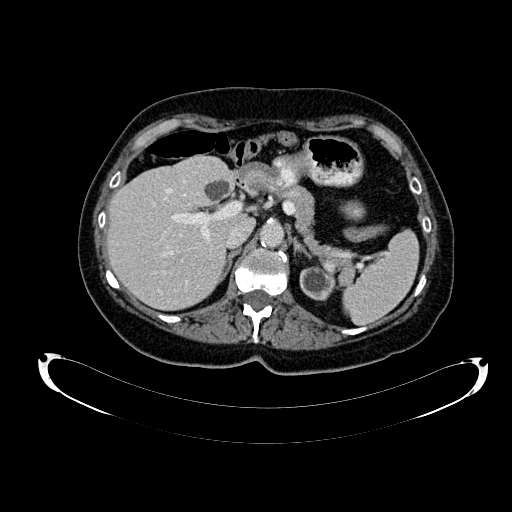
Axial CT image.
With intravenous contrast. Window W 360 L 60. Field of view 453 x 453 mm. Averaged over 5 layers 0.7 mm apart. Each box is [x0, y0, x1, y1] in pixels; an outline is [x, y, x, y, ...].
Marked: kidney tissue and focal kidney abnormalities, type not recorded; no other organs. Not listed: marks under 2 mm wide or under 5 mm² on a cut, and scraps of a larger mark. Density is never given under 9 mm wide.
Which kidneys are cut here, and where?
No right kidney on this image. Left kidney tissue: outline [306, 268, 311, 269, 305, 275, 305, 285, 311, 291, 324, 293, 329, 288, 330, 282, 324, 275, 324, 272, 327, 272, 328, 274, 331, 275, 335, 280, 334, 289, 331, 294, 325, 299, 323, 300, 312, 299, 306, 296, 302, 291, 299, 285, 300, 274], cut through its upper pole.
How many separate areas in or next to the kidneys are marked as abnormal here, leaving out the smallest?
None.
The left kidney shows no marked focal lesion here.